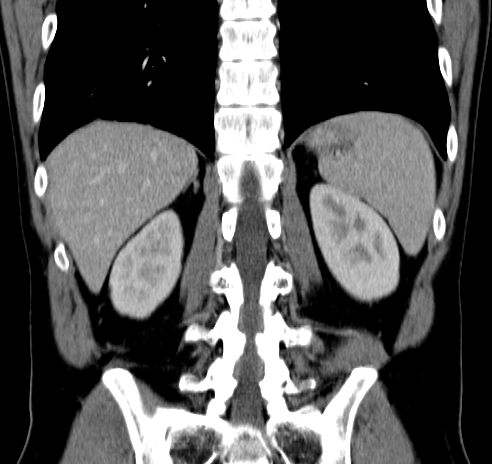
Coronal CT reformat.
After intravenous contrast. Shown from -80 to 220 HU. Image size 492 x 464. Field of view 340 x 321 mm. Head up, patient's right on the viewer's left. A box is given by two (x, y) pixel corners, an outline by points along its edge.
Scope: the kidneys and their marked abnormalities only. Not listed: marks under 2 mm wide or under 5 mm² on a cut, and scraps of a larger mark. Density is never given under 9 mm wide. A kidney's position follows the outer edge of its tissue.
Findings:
Right kidney tissue: outline (167, 210) (173, 211) (178, 216) (181, 224) (182, 238) (184, 241) (179, 276) (175, 281) (175, 285) (172, 291) (149, 316) (134, 317) (129, 315) (123, 315) (116, 310) (111, 294) (110, 280) (115, 261) (120, 251) (131, 239) (140, 232) (152, 219). Left kidney tissue: outline (317, 184) (329, 184) (334, 189) (342, 191) (345, 195) (350, 195) (352, 197) (359, 198) (380, 215) (384, 221) (387, 222) (388, 226) (393, 232) (393, 237) (400, 256) (399, 277) (396, 287) (392, 292) (377, 299) (365, 300) (355, 298) (344, 288) (328, 268) (327, 262) (323, 258) (323, 253) (320, 249) (318, 240) (315, 235) (314, 226) (312, 223) (313, 219) (311, 193) (313, 187).
No focal abnormality is recorded in either kidney on this cut.